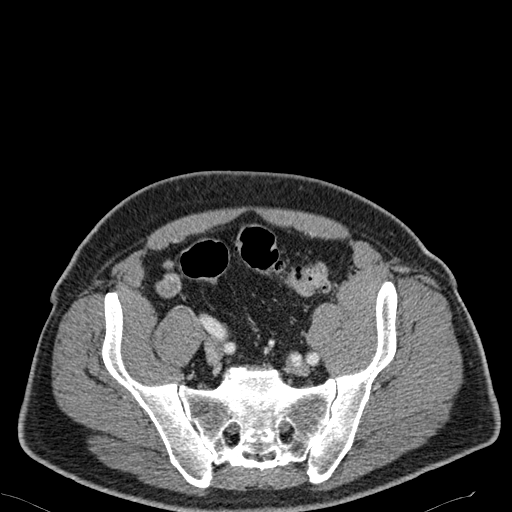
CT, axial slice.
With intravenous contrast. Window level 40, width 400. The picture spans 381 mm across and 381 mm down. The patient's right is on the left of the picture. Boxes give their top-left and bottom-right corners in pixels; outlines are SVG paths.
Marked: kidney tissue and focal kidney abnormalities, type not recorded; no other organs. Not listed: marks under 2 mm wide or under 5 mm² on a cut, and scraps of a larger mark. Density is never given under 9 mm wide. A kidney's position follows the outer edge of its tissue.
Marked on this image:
This slice is about 11 cm below the level of the kidneys and shows no kidney.